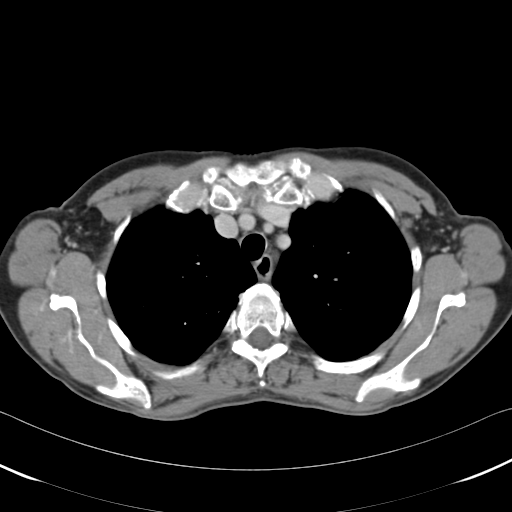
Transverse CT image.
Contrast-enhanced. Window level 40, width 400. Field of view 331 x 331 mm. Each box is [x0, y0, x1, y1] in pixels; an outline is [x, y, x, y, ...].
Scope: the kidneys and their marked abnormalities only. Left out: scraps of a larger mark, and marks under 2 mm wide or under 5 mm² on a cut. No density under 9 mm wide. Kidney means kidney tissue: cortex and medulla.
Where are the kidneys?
No kidney is on this slice, which lies roughly 20 cm above the level of the kidneys.
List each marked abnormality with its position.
None.